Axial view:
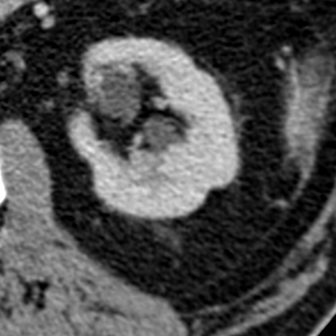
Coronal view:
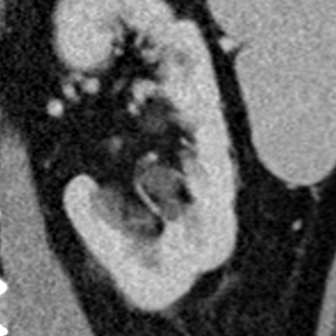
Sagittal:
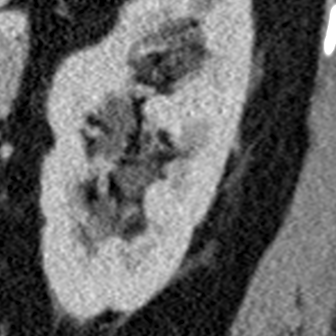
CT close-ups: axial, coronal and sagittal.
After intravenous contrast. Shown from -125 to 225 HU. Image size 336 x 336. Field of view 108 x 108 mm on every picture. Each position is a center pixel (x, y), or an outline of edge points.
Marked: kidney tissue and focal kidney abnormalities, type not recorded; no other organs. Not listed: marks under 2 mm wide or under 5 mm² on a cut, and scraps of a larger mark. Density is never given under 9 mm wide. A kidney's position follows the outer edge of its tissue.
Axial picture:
Left kidney tissue: outline (131, 37) (154, 38) (157, 42) (172, 45) (175, 49) (183, 52) (199, 69) (204, 70) (214, 79) (215, 83) (220, 86) (225, 101) (229, 104) (238, 142) (238, 170) (228, 185) (210, 191) (204, 204) (189, 214) (175, 216) (169, 219) (150, 219) (144, 216) (122, 213) (106, 205) (95, 190) (93, 174) (88, 168) (85, 158) (80, 155) (76, 145) (72, 142) (72, 119) (78, 113) (87, 113) (90, 126) (96, 137) (126, 161) (130, 160) (136, 155) (168, 152) (171, 147) (179, 144) (183, 138) (188, 135) (188, 119) (165, 102) (165, 98) (156, 80) (149, 76) (146, 70) (136, 67) (128, 70) (90, 70) (85, 66) (84, 58) (91, 46) (102, 43) (107, 39).
Area marked in the left renal sinus, at center (120, 92); like every area marked in the sinus, possibly part of the collecting system rather than a lesion; mean about 5 HU, near water density. Marked area at the sinus of the left kidney, at center (162, 131).
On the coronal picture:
Left kidney tissue: outline (62, 0) (163, 0) (171, 8) (176, 17) (196, 24) (200, 34) (204, 38) (209, 56) (213, 62) (216, 80) (220, 88) (224, 118) (229, 128) (231, 141) (231, 156) (236, 182) (234, 196) (236, 235) (229, 257) (218, 268) (201, 276) (179, 301) (164, 311) (147, 311) (134, 305) (124, 296) (113, 279) (90, 253) (81, 238) (66, 210) (65, 192) (70, 184) (79, 176) (89, 176) (97, 184) (105, 201) (126, 230) (146, 239) (152, 239) (160, 235) (167, 222) (184, 210) (190, 203) (186, 168) (195, 152) (195, 137) (181, 123) (171, 104) (165, 97) (161, 62) (153, 46) (144, 36) (136, 31) (126, 30) (111, 46) (109, 57) (103, 65) (87, 69) (72, 69) (62, 62) (55, 46) (55, 17).
Marked area at the sinus of the left kidney, at center (160, 182).
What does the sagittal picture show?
Left kidney tissue: outline (131, 0) (250, 0) (250, 16) (255, 26) (254, 56) (250, 73) (250, 84) (246, 104) (239, 120) (239, 132) (236, 145) (227, 159) (227, 164) (223, 169) (220, 182) (216, 187) (211, 207) (205, 214) (201, 224) (191, 236) (186, 255) (181, 262) (177, 274) (142, 308) (131, 314) (125, 315) (107, 311) (97, 315) (92, 320) (77, 322) (73, 320) (54, 299) (43, 263) (44, 215) (39, 199) (44, 168) (56, 149) (53, 131) (47, 116) (47, 96) (62, 65) (74, 53) (100, 43) (107, 37) (117, 25) (121, 10) (partly outside the picture).
Marked area at the sinus of the left kidney, at center (107, 147). Marked area at the sinus of the left kidney, at center (114, 113). Area marked in the left renal sinus, at center (132, 181).
The marked area at center (162, 131) (axial), center (160, 182) (coronal) and center (132, 181) (sagittal) is one and the same: left renal sinus.